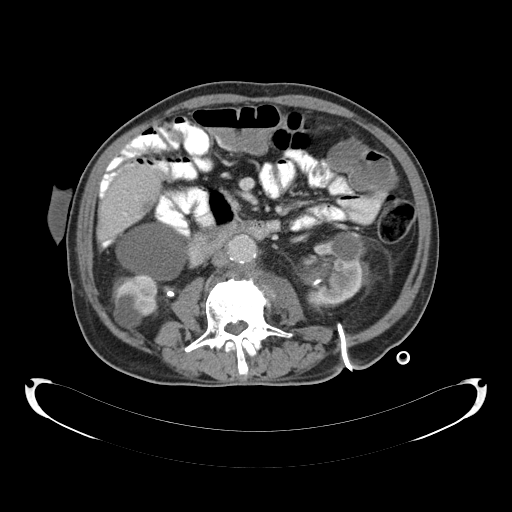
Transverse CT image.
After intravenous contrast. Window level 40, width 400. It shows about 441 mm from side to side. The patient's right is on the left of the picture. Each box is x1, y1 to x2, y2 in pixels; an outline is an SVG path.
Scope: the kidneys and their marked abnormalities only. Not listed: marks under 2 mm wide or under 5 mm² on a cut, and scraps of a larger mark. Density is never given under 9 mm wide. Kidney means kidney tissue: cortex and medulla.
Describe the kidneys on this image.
Right kidney tissue: outline M136 273H141L156 278L155 281L157 285V306L156 310L148 317H144L137 310L136 302L131 296L122 295L121 298L116 301L117 288L119 283L124 278V276L133 277L136 275Z. Left kidney tissue: outline M359 237L362 238L364 243V253L361 257L363 269V285L358 291V293L341 305L327 307H318L313 305L309 300L310 295L313 292L329 288L331 275L333 273L340 275L342 271L341 270L340 272H334L332 270V256L331 255L326 257L316 255L314 253L315 246L332 241L331 249L336 256L344 262H350L353 261L361 251V242Z, cut through its interpolar region.
[{"finding": "focal abnormality", "kidney": "right", "site": "posterolateral part", "size": "45 by 24 mm", "density": "average density 10 HU, close to water in density", "location": "outline M119 277L124 278L119 284L117 289L116 302V303L118 301L121 297V295L132 296L135 299L136 307L143 315L142 324L138 327L124 328L120 326L114 319L113 316L114 306L110 303V298L112 296V288L114 282Z"},
{"finding": "focal abnormality", "kidney": "right", "size": "61 by 49 mm", "density": "about 15 HU inside, close to water in density", "location": "outline M149 222H158L168 225L181 236L186 245L187 255L184 266L181 271L172 279L160 280L140 273L129 271L125 269L118 261L116 249L120 240L129 232Z"},
{"finding": "focal abnormality", "kidney": "left", "site": "anterior part", "size": "27 by 25 mm", "density": "average density 20 HU, close to water in density, darker than the nearby kidney tissue (about 85 HU)", "location": "x1=330 y1=231 x2=362 y2=263"},
{"finding": "focal abnormality", "kidney": "left", "size": "11 by 9 mm", "density": "average density 40 HU, darker than the nearby kidney tissue (about 80 HU)", "location": "x1=335 y1=274 x2=349 y2=288"}]